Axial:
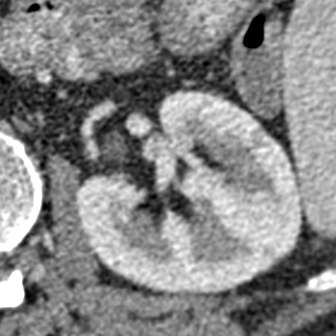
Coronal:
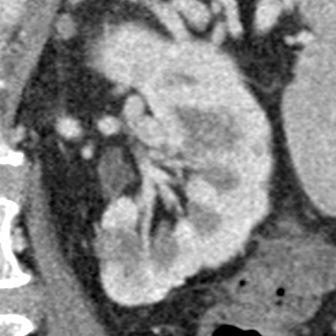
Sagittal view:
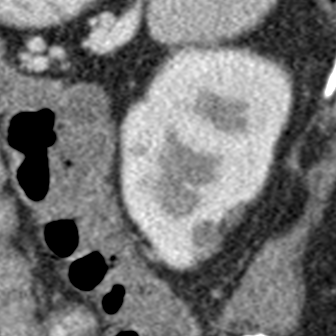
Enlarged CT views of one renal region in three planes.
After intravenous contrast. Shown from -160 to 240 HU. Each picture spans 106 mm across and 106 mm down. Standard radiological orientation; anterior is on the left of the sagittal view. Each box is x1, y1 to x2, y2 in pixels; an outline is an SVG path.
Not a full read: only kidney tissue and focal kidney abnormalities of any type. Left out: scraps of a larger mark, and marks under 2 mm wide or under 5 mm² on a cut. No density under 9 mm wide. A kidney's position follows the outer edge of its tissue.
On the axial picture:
The left renal parenchyma is at x1=73 y1=88 x2=306 y2=297, at the level of its middle third.
| Finding and side | Description | Size on this cut | Attenuation | Position |
|---|---|---|---|---|
| lesion, left kidney | anterolateral part | 6 by 5 mm | - | x1=250 y1=126 x2=268 y2=146 |
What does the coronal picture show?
Left kidney tissue: outline M120 26H139L164 38H189L202 42L226 55L242 75L248 90L254 96L265 114L269 126V151L273 157V172L269 182V205L264 217L247 239L243 250L230 261L214 270H206L194 274L163 300L136 307H125L107 294L101 279V266L104 263H112L122 266L128 273L133 272L138 260L139 241L131 235L127 228H100L101 220L106 209L116 199L130 197L139 206L141 223L147 231H153L164 226L171 227L174 224L176 213L183 210L187 205L188 183L192 175L189 171L181 168L168 155L165 139L162 134V125L154 117L144 97L129 86L113 84L96 68L97 44L103 39L109 29Z.
| Finding and side | Description | Size on this cut | Attenuation | Position |
|---|---|---|---|---|
| lesion, left kidney | medial lower third | 18 by 14 mm | - | outline M107 227H129L131 233L139 239L140 251L138 254V263L136 271L133 273H126L118 265L101 262L94 242V235L97 230Z |
| lesion, left kidney | under 5 mm on this cut | - | - | x1=251 y1=143 x2=267 y2=158 |
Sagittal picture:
Left kidney tissue: outline M196 50H235L246 52L265 62L273 64L285 73L289 81L290 105L286 123L275 147L272 168L263 188L251 204L243 209L234 208L222 217L224 219L232 222L223 236L208 222L195 225L193 227V244L205 251L192 266L184 270H177L156 255L151 241L137 226L128 211L121 176L123 157L121 138L126 117L135 104L143 99L156 76L164 69L167 61L176 53Z.
| Finding and side | Description | Size on this cut | Attenuation | Position |
|---|---|---|---|---|
| lesion, left kidney | smaller than 5 mm in this plane | - | - | x1=127 y1=143 x2=146 y2=159 |
| lesion, left kidney | posterior lower third | 10 by 9 mm | - | outline M201 222H209L219 232L221 241L220 244L216 248L202 249L193 245V236L194 235L193 226Z |
| lesion, left kidney | only its edge is cut here | - | - | x1=220 y1=206 x2=244 y2=223 |
Axial x1=250 y1=126 x2=268 y2=146, coronal x1=251 y1=143 x2=267 y2=158 and sagittal x1=127 y1=143 x2=146 y2=159 show the same lesion: left kidney, anterolateral part, at the junction of the lower third and middle third, 4 mm wide, 5 mm deep and 4 mm tall on these cuts.